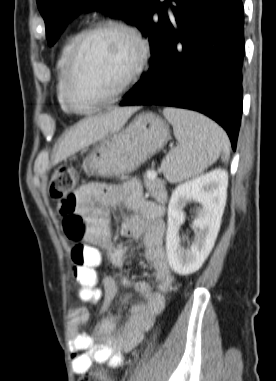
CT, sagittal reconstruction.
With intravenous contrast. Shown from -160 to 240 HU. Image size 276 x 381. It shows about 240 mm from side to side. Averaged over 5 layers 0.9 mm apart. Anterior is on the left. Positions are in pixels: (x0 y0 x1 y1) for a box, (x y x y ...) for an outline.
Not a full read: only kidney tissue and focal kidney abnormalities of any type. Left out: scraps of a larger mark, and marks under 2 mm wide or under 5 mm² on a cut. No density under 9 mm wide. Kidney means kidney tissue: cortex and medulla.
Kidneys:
Left kidney tissue: outline (217 168 222 168 227 171 228 189 227 201 215 246 207 258 206 262 197 272 189 276 178 275 173 271 166 257 165 238 168 228 168 205 171 197 171 192 175 186 178 186 183 182 194 179).
No focal abnormality is marked in the left kidney on this image.